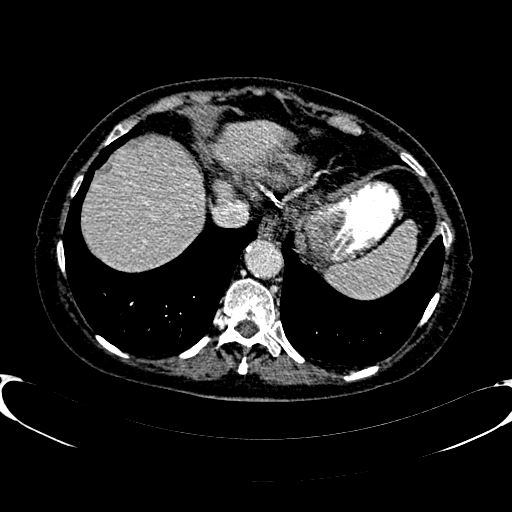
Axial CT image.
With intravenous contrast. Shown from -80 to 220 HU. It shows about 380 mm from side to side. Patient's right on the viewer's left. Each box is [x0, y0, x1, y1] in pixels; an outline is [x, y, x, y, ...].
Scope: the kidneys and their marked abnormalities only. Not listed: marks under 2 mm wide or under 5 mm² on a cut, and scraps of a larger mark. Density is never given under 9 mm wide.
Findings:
The slice lies above the level of the kidney, by roughly 8 cm; no kidney tissue is cut.